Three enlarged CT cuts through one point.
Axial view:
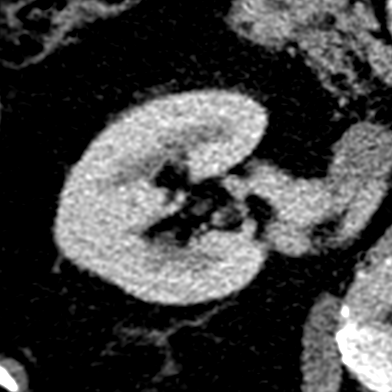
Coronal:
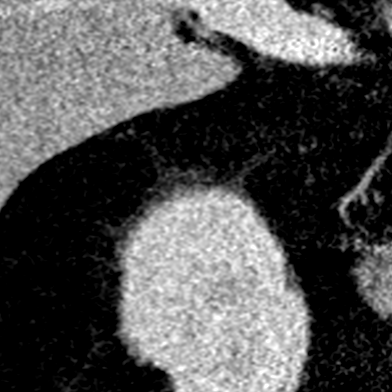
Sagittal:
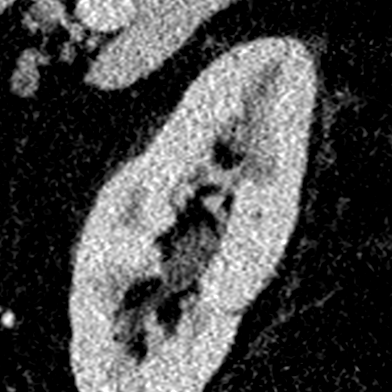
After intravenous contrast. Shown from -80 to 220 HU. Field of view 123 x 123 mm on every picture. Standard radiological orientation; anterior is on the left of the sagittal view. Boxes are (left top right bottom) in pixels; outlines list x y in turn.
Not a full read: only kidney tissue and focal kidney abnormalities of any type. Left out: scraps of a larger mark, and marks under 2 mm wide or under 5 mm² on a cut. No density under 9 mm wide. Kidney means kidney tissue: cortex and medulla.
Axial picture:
Right kidney (53 91 267 308); the slice crosses its middle third.
No focal abnormality is marked in the right kidney on this image.
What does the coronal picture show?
The right renal parenchyma is at (116 193 310 391) (partly outside the picture).
No focal abnormality is marked in the right kidney on this image.
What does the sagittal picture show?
Right kidney (65 29 320 391) (cut off by the picture's edge).
No focal abnormality is marked in the right kidney on this image.